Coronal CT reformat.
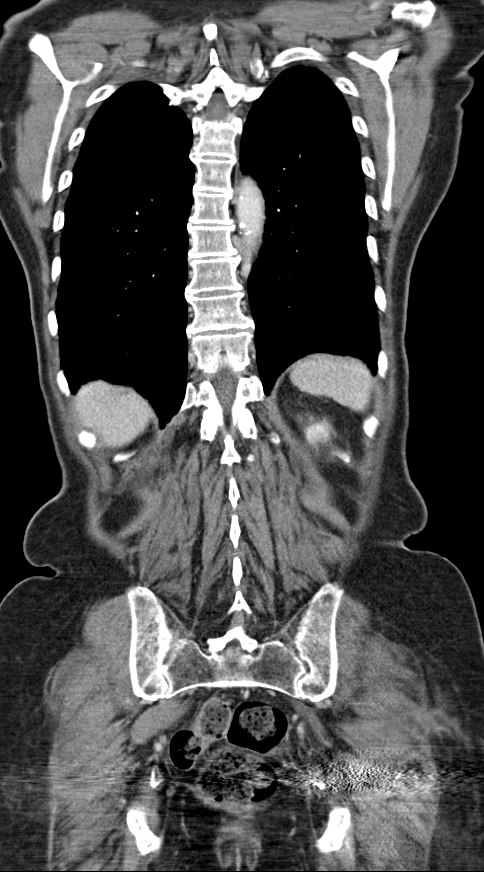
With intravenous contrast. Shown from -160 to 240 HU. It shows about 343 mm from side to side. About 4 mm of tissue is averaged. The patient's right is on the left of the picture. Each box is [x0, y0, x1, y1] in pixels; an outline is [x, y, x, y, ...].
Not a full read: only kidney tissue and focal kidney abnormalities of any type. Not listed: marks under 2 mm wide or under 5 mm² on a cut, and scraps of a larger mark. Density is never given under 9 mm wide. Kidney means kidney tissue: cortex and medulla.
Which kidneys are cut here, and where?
No right kidney on this image. Left kidney tissue: outline [319, 423, 326, 423, 330, 426, 331, 428, 331, 438, 327, 442, 319, 442, 317, 444, 312, 444, 307, 440, 305, 430, 310, 425].
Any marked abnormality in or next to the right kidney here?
No.
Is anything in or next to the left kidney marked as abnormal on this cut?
No. No lesion is recorded in the left kidney on this cut.